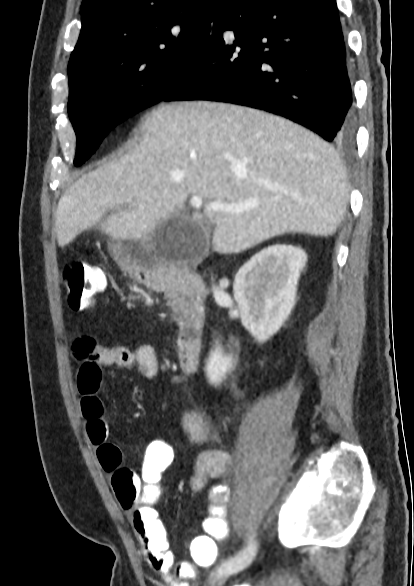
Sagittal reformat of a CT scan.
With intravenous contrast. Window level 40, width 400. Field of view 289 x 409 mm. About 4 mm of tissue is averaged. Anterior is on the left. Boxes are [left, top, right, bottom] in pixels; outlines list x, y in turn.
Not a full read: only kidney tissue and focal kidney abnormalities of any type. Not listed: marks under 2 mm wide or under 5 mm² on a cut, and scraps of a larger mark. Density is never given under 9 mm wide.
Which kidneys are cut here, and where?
Right kidney tissue: in two parts, outline [218, 344, 223, 345, 225, 347, 226, 351, 235, 358, 235, 366, 230, 370, 229, 373, 225, 377, 225, 379, 221, 383, 212, 384, 210, 382, 207, 374, 207, 364, 212, 351, 215, 348, 216, 345] and outline [281, 242, 289, 242, 299, 246, 304, 251, 306, 255, 305, 267, 299, 279, 296, 294, 296, 303, 289, 319, 283, 327, 268, 341, 258, 342, 254, 339, 243, 325, 240, 313, 240, 305, 234, 295, 234, 281, 239, 269, 250, 258, 266, 247].
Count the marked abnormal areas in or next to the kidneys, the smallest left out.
None.
No abnormality is recorded in the right kidney on this cut.